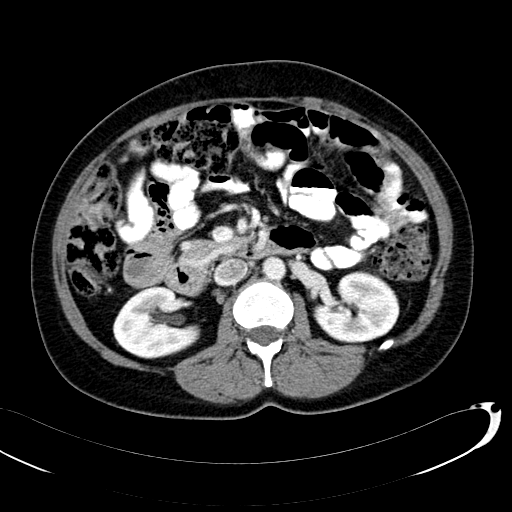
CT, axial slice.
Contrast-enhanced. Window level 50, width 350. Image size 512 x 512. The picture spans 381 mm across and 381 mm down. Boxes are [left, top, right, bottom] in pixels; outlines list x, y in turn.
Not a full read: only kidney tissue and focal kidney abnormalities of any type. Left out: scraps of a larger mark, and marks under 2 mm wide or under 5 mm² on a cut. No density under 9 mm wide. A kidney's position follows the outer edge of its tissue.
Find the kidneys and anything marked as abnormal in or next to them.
Right kidney [111, 285, 201, 359], at the level of its mid portion. Left kidney [314, 269, 402, 345], at the level of its mid portion.
No focal abnormality is recorded in either kidney on this cut.